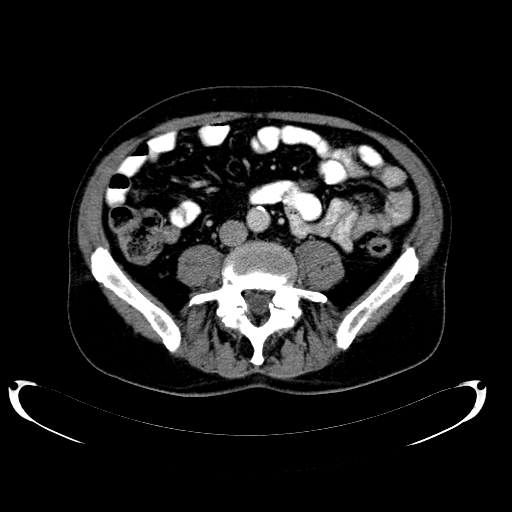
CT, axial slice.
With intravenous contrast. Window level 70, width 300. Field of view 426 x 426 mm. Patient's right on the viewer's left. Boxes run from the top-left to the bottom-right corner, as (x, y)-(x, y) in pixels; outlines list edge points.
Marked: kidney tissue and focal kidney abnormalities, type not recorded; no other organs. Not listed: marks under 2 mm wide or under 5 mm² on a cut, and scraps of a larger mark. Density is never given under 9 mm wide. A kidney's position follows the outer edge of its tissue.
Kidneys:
This slice is less than 3 cm below the level of the kidneys and shows no kidney.